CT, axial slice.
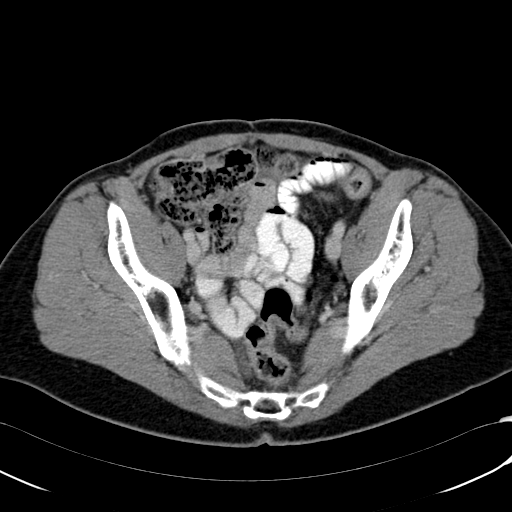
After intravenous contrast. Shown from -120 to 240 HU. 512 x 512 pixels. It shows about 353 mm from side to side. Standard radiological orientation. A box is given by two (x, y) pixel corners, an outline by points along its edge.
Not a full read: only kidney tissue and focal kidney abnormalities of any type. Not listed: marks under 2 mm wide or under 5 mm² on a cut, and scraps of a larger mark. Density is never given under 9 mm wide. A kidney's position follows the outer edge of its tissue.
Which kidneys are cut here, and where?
No kidney is on this slice, which lies roughly 11 cm below the level of the kidneys.
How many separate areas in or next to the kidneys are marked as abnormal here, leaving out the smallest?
None.